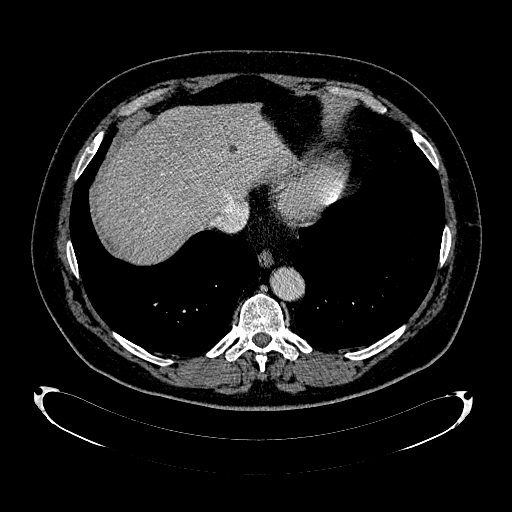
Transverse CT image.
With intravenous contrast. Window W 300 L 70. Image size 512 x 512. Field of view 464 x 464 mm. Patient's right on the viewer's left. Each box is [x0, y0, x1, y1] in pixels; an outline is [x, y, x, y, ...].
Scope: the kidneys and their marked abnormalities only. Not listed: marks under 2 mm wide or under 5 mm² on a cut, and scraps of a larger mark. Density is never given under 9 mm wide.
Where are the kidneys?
No kidney is on this slice, which lies about 6 cm above the level of the kidneys.
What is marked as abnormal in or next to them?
None.